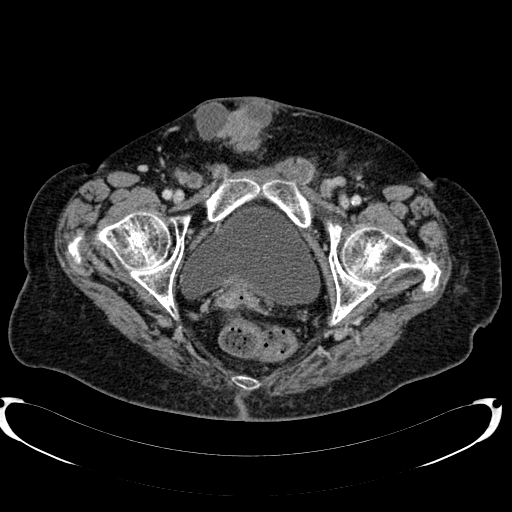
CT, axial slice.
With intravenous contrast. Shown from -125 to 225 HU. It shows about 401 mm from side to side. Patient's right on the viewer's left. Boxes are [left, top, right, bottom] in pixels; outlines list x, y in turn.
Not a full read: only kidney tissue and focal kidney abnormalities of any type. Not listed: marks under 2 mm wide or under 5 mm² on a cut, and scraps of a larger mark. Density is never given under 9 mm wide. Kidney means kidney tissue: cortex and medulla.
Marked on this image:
The slice lies below the level of the kidneys, by about 15 cm; no kidney tissue is cut.